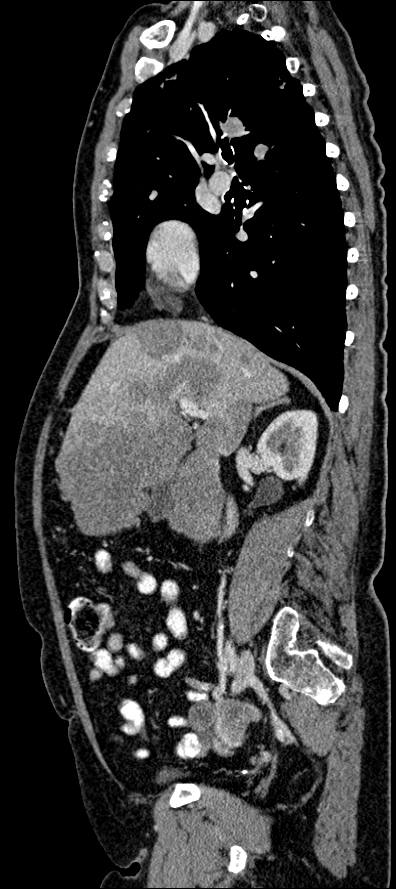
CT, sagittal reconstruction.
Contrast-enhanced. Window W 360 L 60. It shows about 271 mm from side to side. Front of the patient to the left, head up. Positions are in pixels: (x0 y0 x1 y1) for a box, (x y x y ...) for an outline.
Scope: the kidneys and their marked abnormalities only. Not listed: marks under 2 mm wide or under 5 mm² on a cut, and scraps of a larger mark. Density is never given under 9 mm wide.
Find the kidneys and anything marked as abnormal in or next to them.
The right renal parenchyma is at (255 407 321 485).
The right kidney shows no marked focal lesion here.